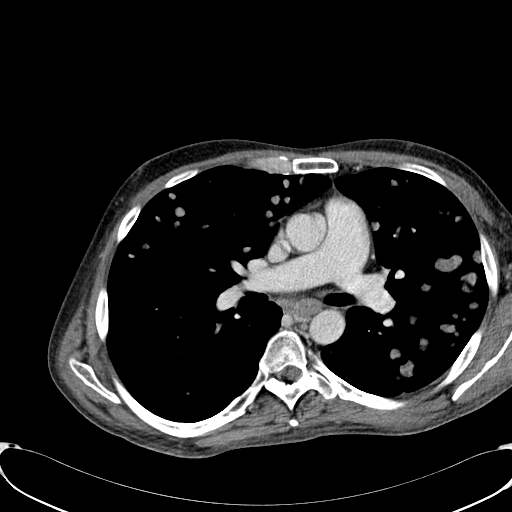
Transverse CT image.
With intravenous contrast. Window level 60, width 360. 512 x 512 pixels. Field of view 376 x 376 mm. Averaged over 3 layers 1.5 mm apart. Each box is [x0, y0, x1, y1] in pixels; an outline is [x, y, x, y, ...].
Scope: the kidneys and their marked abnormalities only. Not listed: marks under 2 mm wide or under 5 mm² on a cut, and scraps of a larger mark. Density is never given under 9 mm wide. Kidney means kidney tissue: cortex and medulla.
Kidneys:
This slice is about 15 cm above the level of the kidneys and shows no kidney.